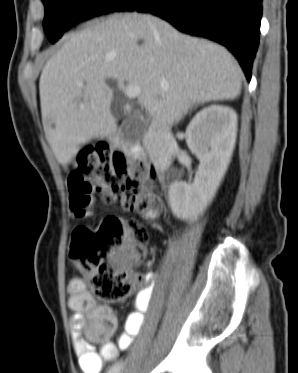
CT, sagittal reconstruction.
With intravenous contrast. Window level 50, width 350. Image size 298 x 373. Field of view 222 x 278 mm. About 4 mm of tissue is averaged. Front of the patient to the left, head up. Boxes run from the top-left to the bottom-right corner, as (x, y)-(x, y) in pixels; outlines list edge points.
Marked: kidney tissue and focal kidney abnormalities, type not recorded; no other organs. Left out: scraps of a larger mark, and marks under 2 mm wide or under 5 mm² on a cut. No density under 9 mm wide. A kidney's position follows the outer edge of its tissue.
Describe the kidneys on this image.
The right renal parenchyma is at (166, 103)-(240, 224).